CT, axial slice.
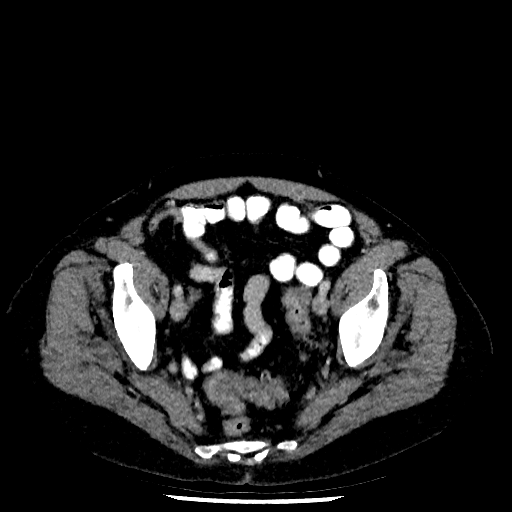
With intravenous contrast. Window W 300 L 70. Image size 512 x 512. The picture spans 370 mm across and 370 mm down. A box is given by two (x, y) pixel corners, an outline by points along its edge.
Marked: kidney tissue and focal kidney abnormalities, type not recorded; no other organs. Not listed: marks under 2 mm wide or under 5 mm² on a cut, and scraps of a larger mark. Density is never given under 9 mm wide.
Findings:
No kidney is on this slice, which lies roughly 10 cm below the level of the kidneys.